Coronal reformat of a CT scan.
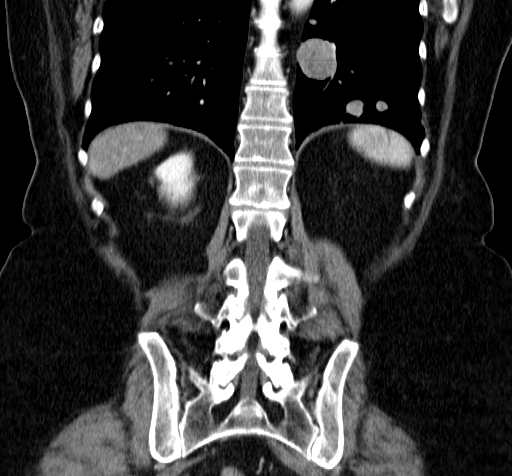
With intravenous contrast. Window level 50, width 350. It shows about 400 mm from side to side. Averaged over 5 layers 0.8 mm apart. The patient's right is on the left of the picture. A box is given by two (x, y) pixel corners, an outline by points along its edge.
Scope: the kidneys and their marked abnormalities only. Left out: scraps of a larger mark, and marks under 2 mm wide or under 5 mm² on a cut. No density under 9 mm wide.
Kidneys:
The right renal parenchyma is at (154, 152)-(195, 206). The left kidney is not seen on this cut.
No focal abnormality is recorded in the right kidney on this cut.